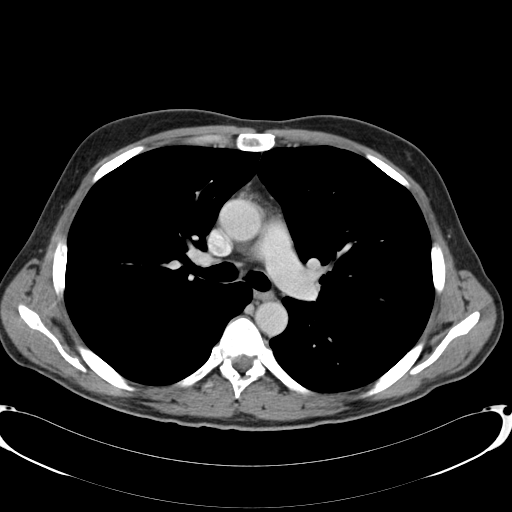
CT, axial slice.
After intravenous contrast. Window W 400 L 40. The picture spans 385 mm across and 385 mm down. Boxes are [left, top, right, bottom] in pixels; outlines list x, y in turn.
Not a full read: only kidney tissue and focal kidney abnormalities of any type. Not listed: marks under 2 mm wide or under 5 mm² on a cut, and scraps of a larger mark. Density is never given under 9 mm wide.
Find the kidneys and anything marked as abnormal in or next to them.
The slice lies above the level of the kidneys, by about 19 cm; no kidney tissue is cut.